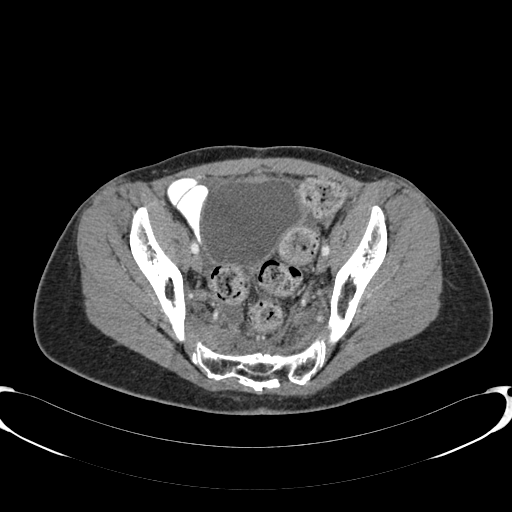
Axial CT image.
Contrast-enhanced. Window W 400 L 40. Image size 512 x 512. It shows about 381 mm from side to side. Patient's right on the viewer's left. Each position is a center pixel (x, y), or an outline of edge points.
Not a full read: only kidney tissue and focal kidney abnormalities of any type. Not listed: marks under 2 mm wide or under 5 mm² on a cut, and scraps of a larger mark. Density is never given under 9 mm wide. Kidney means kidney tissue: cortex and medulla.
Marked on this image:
The slice lies below the level of the kidneys, by about 10 cm; no kidney tissue is cut.